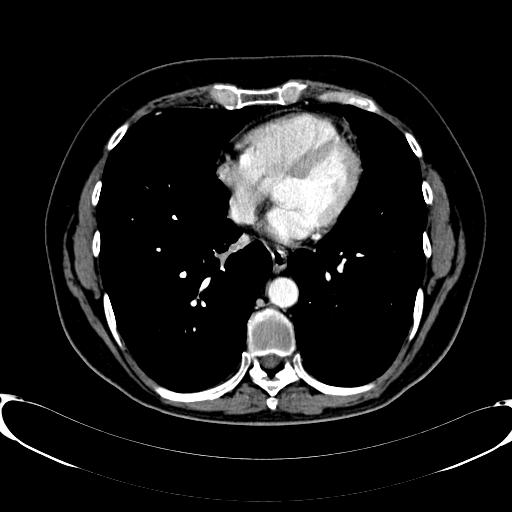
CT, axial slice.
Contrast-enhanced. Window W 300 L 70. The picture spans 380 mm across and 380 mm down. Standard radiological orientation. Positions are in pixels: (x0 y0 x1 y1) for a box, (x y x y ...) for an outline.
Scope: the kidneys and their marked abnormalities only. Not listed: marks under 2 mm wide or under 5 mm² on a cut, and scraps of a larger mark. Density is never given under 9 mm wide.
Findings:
The slice lies above the level of the kidneys, by about 12 cm; no kidney tissue is cut.